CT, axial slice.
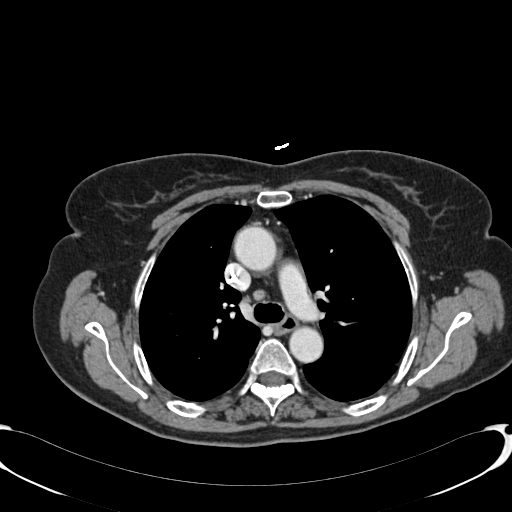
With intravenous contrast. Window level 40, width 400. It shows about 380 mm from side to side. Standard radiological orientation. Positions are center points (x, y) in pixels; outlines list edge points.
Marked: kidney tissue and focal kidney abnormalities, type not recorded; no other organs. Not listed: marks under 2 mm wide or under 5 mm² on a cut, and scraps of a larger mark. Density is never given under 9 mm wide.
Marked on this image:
This slice is roughly 17 cm above the level of the kidneys and shows no kidney.